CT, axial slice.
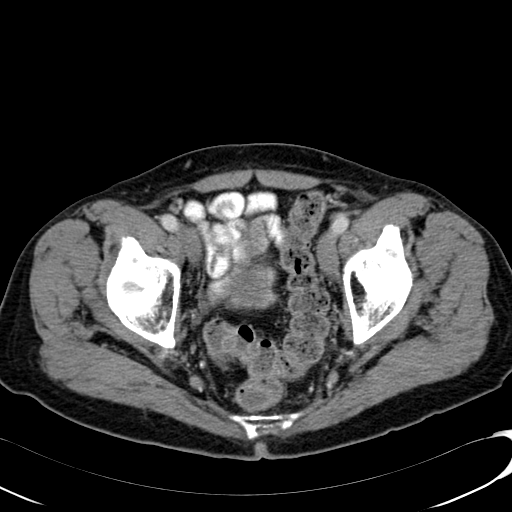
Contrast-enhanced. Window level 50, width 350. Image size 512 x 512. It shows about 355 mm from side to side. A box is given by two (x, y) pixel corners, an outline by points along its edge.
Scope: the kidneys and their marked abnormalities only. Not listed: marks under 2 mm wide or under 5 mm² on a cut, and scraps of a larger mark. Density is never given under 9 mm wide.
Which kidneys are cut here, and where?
The slice lies below the level of the kidneys, by about 14 cm; no kidney tissue is cut.
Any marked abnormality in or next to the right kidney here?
No.
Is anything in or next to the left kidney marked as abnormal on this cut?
No.